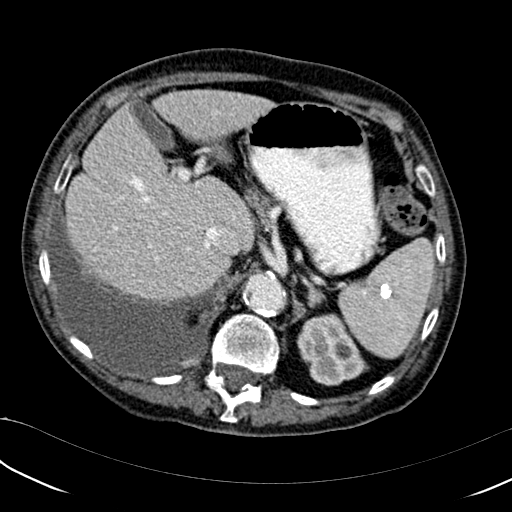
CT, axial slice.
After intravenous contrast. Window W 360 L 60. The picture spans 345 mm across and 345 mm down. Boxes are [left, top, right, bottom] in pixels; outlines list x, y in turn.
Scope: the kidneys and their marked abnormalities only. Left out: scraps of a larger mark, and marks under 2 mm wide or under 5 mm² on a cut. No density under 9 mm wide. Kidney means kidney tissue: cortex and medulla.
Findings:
No right kidney on this image. Left kidney [296, 313, 366, 388], cut through its upper pole.
Focal abnormality of the left kidney, lateral part, 14 x 12 mm, at [333, 340, 353, 362]; mean about 10 HU, lower than the kidney tissue beside it (about 115 HU).